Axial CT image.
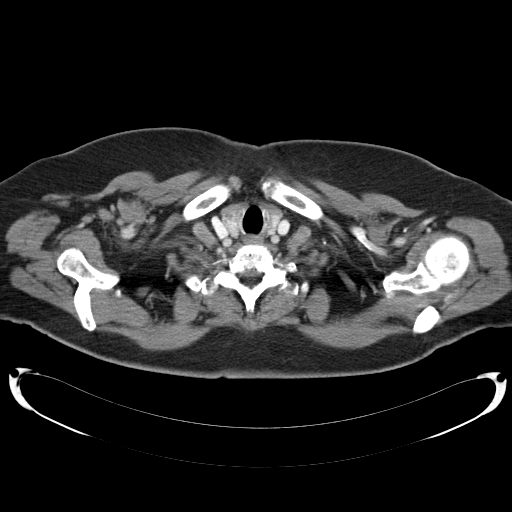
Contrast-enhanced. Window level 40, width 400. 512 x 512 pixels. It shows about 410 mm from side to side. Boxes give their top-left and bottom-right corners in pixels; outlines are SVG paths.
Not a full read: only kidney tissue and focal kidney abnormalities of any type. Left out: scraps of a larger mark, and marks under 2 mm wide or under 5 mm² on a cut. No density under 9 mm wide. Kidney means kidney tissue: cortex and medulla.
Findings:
No kidney is on this slice, which lies roughly 32 cm above the level of the kidney.